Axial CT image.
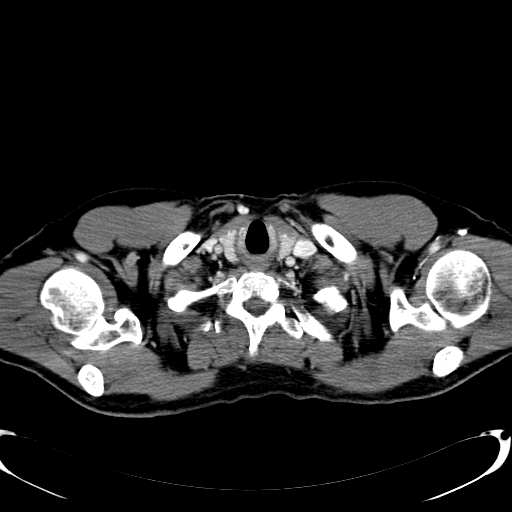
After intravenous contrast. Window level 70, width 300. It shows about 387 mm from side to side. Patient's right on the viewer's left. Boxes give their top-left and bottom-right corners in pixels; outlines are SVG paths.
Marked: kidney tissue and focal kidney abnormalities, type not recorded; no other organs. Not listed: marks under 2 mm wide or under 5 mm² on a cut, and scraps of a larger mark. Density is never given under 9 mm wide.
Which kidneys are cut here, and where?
No kidney is on this slice, which lies about 25 cm above the level of the kidney.
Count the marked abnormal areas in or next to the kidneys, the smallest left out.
None.